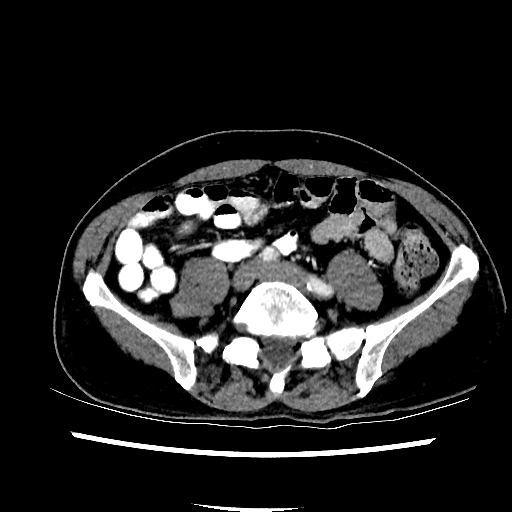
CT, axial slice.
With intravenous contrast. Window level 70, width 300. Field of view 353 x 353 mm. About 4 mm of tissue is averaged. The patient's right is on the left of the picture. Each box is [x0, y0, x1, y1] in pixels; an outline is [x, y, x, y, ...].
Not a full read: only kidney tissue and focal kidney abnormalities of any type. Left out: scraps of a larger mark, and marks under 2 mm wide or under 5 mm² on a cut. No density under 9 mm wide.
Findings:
The slice lies below the level of the kidneys, by about 6 cm; no kidney tissue is cut.